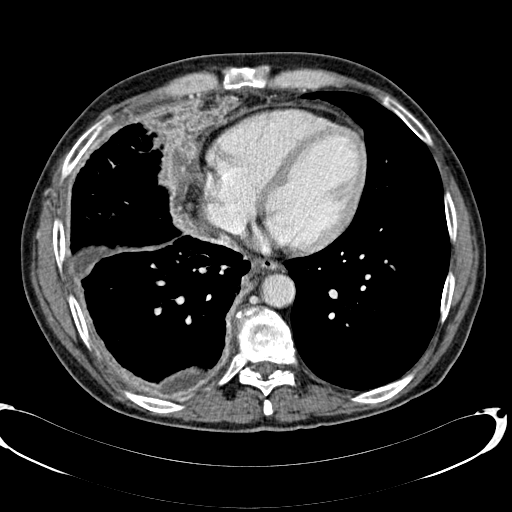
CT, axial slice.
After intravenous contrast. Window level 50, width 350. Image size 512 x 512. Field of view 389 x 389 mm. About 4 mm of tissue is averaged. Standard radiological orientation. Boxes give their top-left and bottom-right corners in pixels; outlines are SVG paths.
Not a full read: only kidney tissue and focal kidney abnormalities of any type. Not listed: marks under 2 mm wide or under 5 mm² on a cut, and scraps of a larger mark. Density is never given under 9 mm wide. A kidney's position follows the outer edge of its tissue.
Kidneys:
The slice lies above the level of the kidney, by about 9 cm; no kidney tissue is cut.